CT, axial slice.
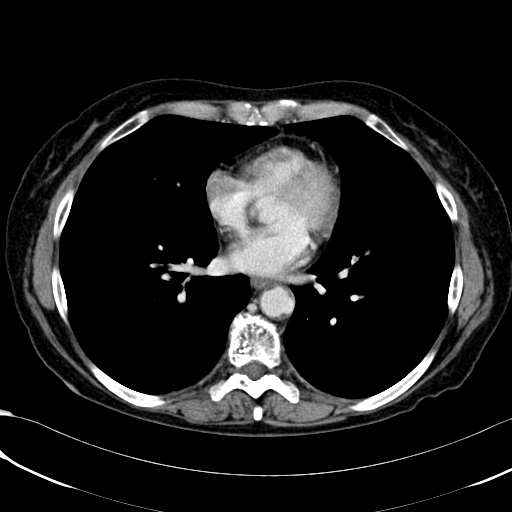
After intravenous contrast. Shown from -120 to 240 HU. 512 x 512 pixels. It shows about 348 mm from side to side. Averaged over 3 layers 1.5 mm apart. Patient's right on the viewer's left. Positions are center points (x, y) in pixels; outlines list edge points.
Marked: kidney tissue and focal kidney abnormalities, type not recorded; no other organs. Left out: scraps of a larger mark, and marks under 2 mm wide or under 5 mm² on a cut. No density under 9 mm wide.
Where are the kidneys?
No kidney is on this slice, which lies roughly 11 cm above the level of the kidneys.
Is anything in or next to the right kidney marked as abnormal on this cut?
No.
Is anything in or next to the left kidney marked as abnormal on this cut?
No.